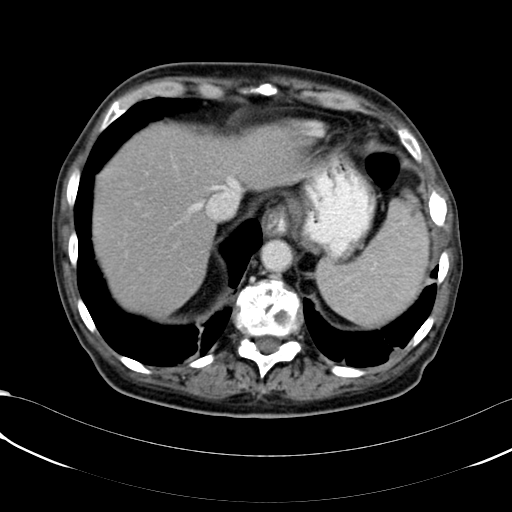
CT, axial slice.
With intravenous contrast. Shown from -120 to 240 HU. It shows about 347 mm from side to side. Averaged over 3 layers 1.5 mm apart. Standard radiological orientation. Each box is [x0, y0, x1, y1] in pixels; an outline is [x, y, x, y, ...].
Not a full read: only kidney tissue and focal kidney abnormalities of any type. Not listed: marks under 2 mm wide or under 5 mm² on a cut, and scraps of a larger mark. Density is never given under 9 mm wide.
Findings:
This slice is less than 3 cm above the level of the kidneys and shows no kidney.